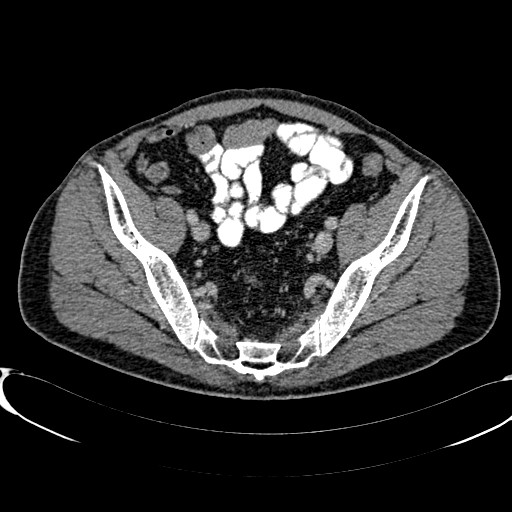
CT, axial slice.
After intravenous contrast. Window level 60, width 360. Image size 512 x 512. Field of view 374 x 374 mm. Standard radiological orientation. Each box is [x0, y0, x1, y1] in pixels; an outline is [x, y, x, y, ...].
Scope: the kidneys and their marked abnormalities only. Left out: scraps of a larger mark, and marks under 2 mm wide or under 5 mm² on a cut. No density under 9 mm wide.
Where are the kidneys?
The slice lies below the level of the kidneys, by about 12 cm; no kidney tissue is cut.
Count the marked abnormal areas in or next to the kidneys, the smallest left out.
None.